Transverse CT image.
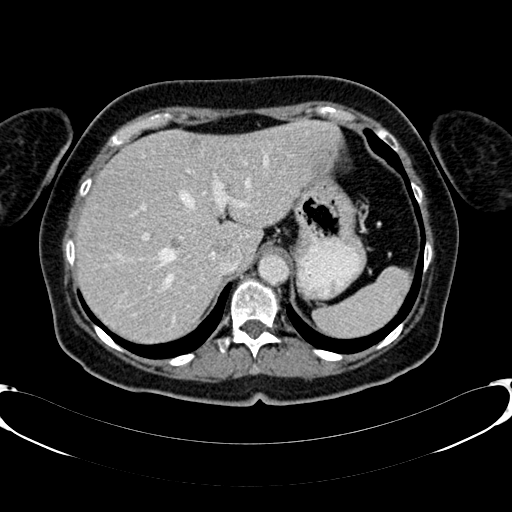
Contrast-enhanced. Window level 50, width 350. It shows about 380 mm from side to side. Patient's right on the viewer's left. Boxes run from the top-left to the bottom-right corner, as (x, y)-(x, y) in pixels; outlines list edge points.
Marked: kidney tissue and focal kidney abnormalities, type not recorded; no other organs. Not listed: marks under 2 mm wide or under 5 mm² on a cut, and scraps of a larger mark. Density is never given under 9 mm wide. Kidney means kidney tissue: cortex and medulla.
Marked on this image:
This slice is roughly 3 cm above the level of the kidney and shows no kidney.